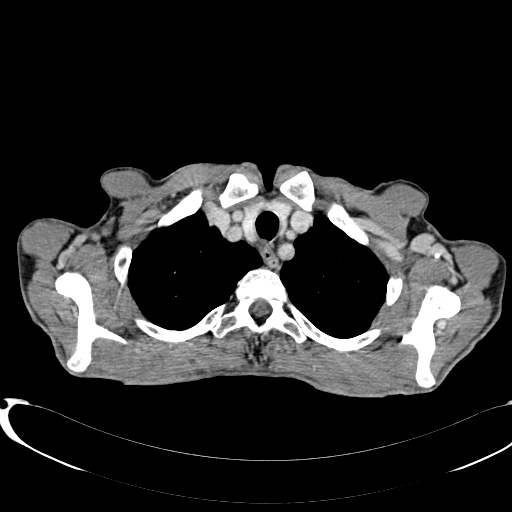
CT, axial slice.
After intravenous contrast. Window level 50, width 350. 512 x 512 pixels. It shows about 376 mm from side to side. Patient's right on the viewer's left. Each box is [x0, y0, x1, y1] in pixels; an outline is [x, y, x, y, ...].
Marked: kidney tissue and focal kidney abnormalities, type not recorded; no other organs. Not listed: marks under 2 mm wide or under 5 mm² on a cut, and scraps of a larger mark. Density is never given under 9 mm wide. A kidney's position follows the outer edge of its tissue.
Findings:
No kidney is on this slice, which lies roughly 23 cm above the level of the kidneys.